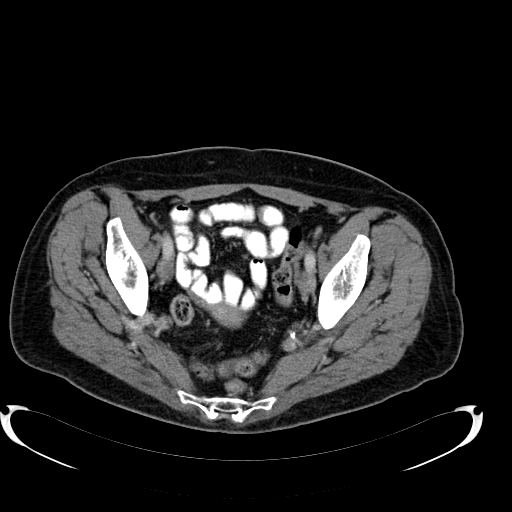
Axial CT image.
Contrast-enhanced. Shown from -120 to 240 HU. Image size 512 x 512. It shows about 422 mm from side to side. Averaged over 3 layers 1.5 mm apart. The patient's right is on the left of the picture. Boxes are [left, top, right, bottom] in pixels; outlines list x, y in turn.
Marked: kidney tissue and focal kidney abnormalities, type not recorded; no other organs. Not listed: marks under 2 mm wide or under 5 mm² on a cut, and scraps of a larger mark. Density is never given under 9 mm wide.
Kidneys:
The slice lies below the level of the kidneys, by about 13 cm; no kidney tissue is cut.